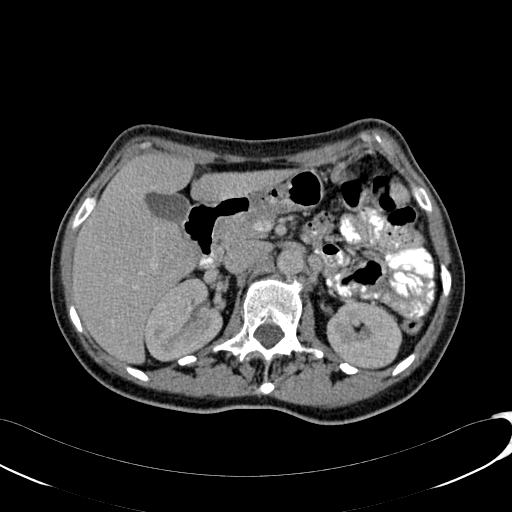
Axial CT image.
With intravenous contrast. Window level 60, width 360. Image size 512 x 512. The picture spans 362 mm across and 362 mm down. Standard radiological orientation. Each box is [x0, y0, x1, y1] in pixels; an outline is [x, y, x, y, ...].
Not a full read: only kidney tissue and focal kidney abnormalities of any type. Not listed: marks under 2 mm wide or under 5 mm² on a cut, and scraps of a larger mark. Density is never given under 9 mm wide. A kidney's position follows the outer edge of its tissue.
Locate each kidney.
The right renal parenchyma is at [144, 277, 224, 364], cut through its mid portion. Left kidney tissue: [325, 301, 403, 370].
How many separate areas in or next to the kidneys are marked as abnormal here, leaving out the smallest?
None.
No abnormality is recorded in either kidney on this cut.